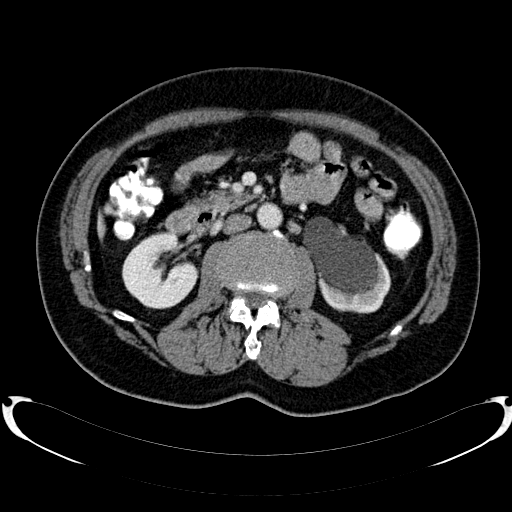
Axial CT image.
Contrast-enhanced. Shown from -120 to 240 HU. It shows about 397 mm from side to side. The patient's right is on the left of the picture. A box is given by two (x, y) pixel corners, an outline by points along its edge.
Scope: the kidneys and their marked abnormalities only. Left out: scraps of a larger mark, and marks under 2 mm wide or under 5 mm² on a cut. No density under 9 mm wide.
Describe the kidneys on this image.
Right kidney (120, 232)-(198, 310), at the level of its middle third. The left renal parenchyma is at (317, 252)-(393, 314), at the level of its middle third.
No focal abnormality is marked in either kidney on this image.